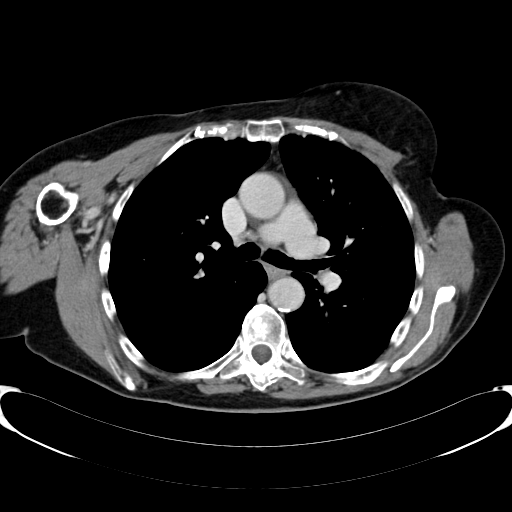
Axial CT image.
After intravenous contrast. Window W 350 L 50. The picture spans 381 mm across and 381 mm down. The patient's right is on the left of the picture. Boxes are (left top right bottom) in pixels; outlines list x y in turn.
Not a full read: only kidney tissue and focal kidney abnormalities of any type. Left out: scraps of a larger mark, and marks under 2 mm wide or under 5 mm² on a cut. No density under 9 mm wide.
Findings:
This slice is roughly 12 cm above the level of the kidneys and shows no kidney.